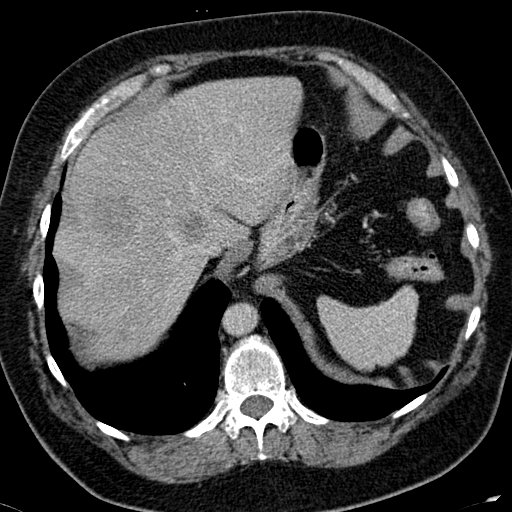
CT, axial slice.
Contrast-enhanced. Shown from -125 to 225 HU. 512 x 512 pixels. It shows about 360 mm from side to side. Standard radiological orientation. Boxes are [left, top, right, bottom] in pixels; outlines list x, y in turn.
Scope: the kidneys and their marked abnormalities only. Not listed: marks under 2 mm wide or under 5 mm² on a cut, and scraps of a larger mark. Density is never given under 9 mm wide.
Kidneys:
The slice lies above the level of the kidneys, by roughly 3 cm; no kidney tissue is cut.